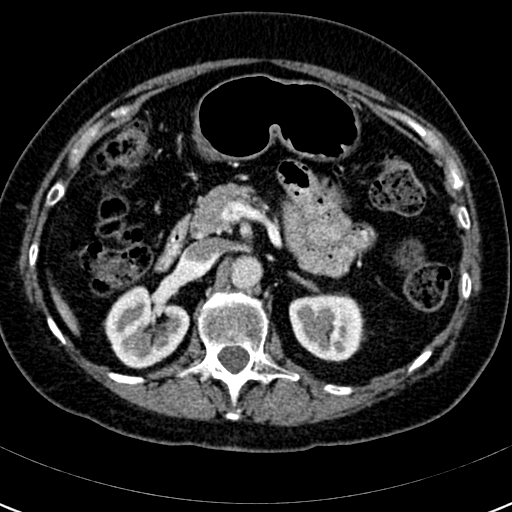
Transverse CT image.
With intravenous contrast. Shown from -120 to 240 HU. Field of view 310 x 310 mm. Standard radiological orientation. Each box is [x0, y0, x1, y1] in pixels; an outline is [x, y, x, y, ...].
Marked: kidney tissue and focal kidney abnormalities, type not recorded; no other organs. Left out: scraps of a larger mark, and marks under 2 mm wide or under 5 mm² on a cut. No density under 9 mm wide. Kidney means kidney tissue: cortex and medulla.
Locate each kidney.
The right renal parenchyma is at [105, 287, 192, 370]. The left renal parenchyma is at [287, 294, 364, 363], at the level of its upper pole.
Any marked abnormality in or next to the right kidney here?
No. The right kidney shows no marked lesion here.
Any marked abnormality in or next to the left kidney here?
No. No lesion is recorded in the left kidney on this cut.